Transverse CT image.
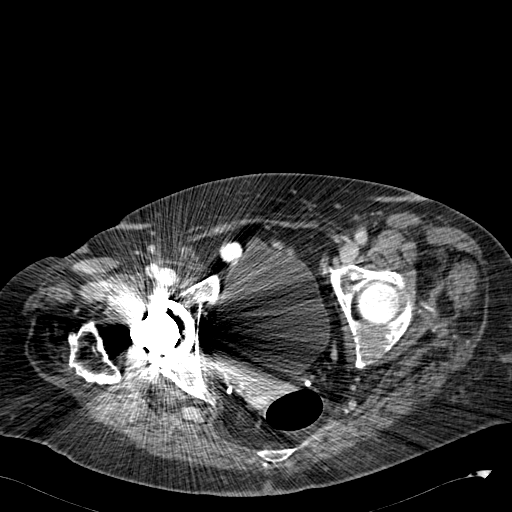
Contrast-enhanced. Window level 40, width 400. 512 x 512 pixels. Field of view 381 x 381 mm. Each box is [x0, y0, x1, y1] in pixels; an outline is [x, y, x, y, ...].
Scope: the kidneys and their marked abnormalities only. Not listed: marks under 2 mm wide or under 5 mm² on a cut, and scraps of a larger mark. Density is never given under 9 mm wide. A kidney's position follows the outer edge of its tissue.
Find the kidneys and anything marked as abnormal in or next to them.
The slice lies below the level of the kidneys, by roughly 13 cm; no kidney tissue is cut.